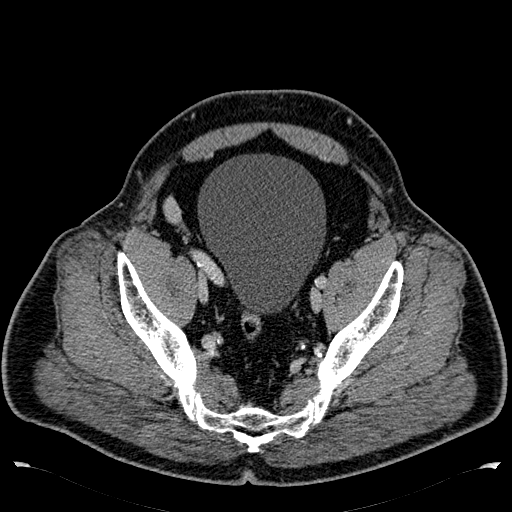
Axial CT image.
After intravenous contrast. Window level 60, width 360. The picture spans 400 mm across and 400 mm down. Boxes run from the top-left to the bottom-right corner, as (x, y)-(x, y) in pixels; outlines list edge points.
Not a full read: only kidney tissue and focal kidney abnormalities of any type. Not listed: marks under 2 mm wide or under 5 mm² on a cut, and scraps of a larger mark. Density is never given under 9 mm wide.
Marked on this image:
The slice lies below the level of the kidneys, by about 12 cm; no kidney tissue is cut.